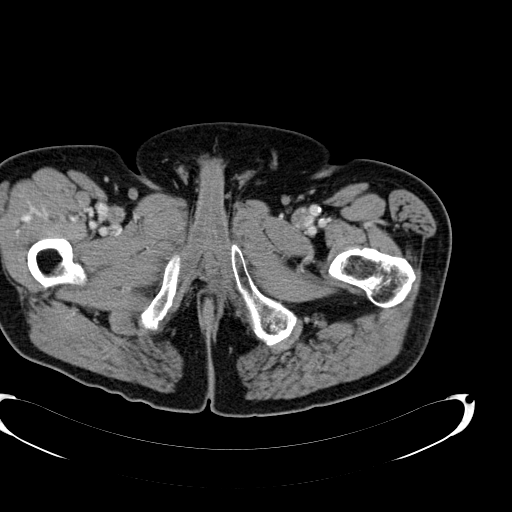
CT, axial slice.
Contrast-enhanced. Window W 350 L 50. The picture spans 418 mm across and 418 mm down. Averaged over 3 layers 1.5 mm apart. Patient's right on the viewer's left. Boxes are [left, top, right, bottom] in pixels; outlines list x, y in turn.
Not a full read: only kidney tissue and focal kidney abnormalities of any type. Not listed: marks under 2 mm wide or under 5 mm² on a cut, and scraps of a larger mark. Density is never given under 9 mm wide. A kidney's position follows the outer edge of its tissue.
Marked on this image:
No kidney is on this slice, which lies about 20 cm below the level of the kidneys.